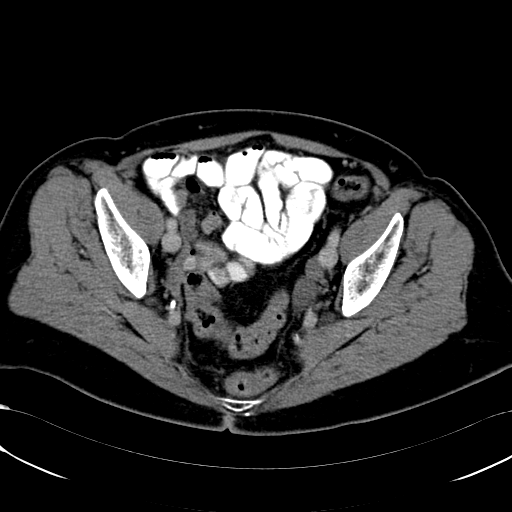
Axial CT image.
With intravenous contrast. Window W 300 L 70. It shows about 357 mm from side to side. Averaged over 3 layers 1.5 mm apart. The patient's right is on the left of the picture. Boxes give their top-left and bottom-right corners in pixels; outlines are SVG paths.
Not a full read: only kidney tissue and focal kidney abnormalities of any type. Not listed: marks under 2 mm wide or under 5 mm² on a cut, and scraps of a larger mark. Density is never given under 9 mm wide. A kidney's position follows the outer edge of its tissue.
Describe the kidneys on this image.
This slice is roughly 9 cm below the level of the kidneys and shows no kidney.